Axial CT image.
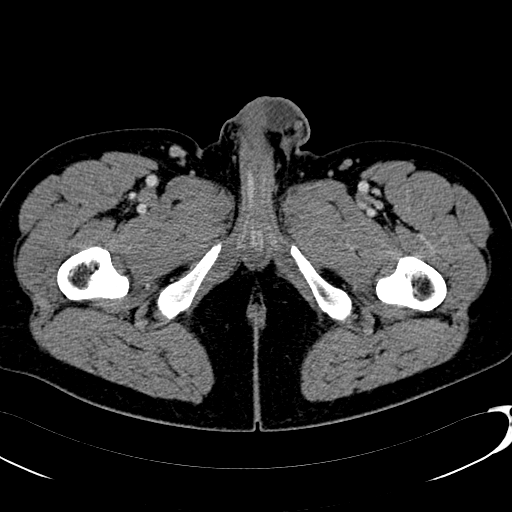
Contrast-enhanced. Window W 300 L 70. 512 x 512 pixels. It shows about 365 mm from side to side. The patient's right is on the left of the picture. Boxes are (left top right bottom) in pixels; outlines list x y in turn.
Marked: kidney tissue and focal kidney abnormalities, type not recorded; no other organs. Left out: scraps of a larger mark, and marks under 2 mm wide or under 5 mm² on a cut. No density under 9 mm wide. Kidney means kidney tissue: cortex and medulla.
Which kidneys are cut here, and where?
This slice is roughly 26 cm below the level of the kidneys and shows no kidney.
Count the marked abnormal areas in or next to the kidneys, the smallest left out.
None.